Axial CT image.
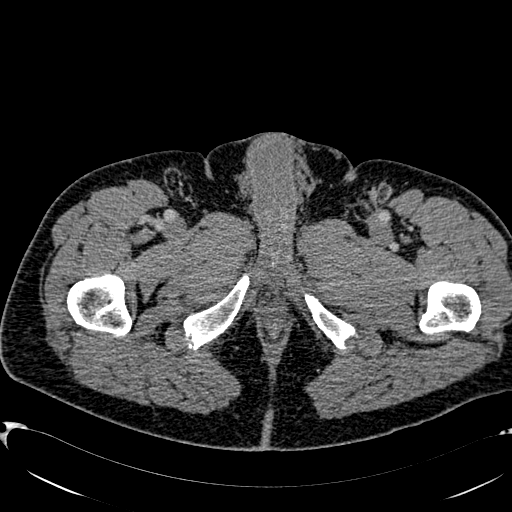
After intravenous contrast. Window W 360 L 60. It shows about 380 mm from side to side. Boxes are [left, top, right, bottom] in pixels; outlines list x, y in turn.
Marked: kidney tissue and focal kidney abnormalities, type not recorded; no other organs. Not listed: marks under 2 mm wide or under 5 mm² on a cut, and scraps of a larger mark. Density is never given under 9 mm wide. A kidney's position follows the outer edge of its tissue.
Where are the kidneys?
No kidney is on this slice, which lies roughly 25 cm below the level of the kidney.
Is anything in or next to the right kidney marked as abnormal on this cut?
No.
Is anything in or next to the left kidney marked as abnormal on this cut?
No.